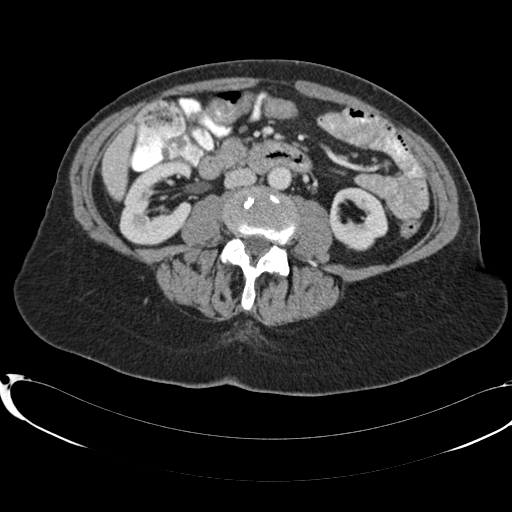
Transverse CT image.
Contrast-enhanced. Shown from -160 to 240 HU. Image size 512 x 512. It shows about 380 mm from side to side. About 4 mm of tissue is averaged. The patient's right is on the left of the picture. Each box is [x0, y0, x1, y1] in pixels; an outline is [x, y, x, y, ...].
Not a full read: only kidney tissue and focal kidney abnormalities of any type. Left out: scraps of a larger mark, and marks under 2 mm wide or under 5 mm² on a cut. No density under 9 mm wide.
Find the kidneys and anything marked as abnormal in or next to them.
Right kidney tissue: outline [164, 163, 186, 163, 190, 166, 190, 171, 192, 172, 190, 175, 171, 175, 170, 177, 161, 179, 157, 182, 152, 187, 152, 190, 154, 192, 148, 200, 148, 216, 151, 218, 166, 216, 167, 214, 173, 212, 183, 202, 189, 203, 190, 212, 187, 215, 185, 221, 183, 222, 181, 228, 162, 243, 133, 243, 124, 236, 120, 228, 121, 214, 123, 213, 125, 206, 125, 198, 127, 197, 128, 191, 131, 188, 132, 183, 141, 174, 151, 170, 152, 168, 162, 166], at the level of its mid portion. Left kidney tissue: outline [350, 188, 364, 190, 377, 198, 383, 206, 384, 213, 387, 218, 387, 232, 383, 236, 379, 237, 372, 246, 367, 249, 354, 249, 342, 243, 335, 237, 331, 226, 331, 209, 335, 196, 339, 191].
No focal abnormality is marked in either kidney on this image.